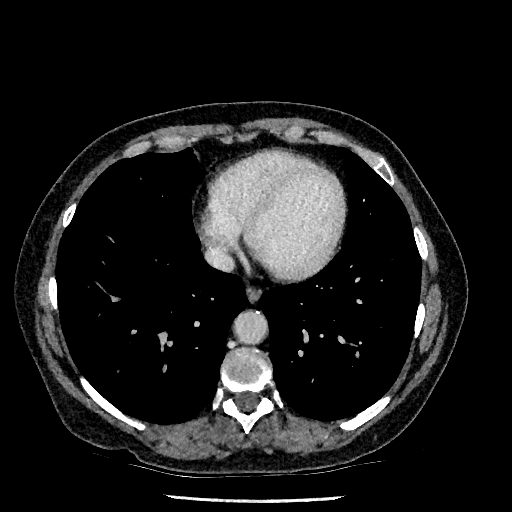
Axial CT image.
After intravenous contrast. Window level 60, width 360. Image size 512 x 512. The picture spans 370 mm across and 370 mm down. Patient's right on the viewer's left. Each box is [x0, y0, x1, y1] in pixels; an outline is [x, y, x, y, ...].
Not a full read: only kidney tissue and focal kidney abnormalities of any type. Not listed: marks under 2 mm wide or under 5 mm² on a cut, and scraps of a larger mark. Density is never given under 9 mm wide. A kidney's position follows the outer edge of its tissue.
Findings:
This slice is about 8 cm above the level of the kidneys and shows no kidney.